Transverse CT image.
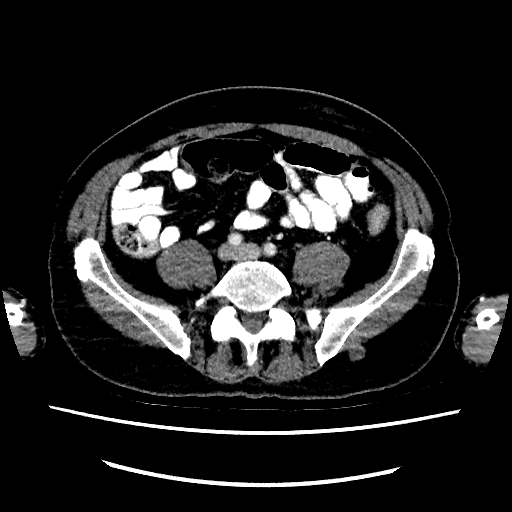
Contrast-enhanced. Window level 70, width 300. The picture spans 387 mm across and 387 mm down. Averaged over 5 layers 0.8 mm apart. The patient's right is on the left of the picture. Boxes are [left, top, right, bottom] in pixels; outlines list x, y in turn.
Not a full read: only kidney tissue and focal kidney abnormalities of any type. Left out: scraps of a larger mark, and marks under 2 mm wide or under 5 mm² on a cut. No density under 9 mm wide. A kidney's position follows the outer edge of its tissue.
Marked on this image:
The slice lies below the level of the kidney, by about 6 cm; no kidney tissue is cut.